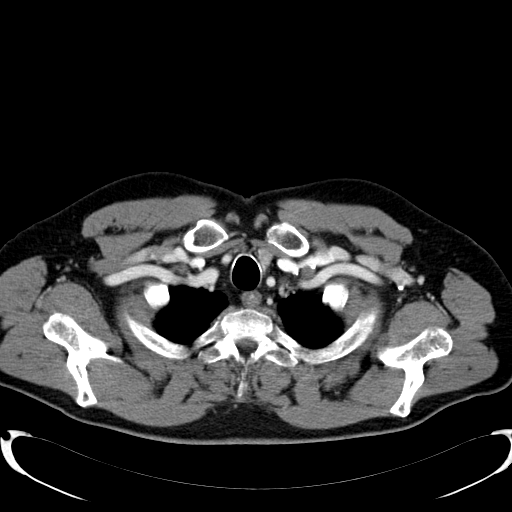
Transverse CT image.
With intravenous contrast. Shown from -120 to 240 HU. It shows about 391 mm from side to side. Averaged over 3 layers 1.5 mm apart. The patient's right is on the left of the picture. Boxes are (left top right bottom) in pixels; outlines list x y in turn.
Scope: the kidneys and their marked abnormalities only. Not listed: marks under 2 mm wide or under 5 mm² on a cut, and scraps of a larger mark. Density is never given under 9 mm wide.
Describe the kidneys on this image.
This slice is roughly 30 cm above the level of the kidney and shows no kidney.